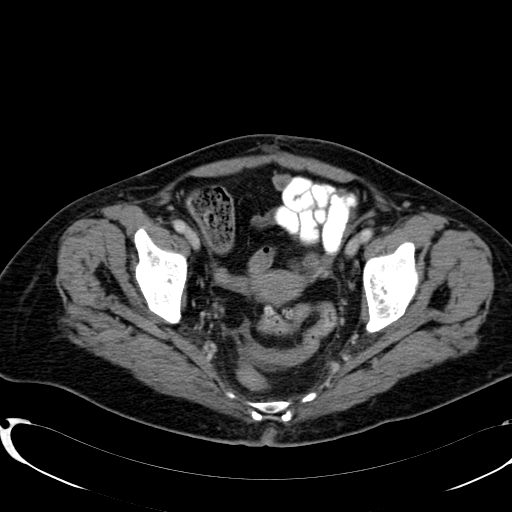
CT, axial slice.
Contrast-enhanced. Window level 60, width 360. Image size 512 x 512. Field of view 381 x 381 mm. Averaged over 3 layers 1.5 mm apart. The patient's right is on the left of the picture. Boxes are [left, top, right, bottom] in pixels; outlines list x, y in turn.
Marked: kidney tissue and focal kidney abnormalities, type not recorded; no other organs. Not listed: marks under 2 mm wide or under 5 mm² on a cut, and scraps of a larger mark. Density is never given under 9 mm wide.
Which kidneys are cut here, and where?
This slice is roughly 12 cm below the level of the kidneys and shows no kidney.
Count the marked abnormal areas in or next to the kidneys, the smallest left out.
None.